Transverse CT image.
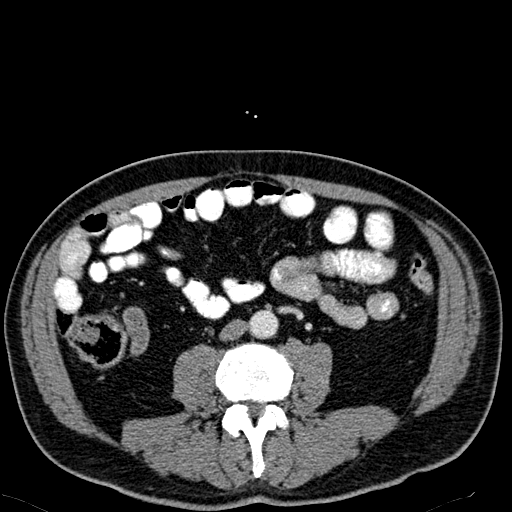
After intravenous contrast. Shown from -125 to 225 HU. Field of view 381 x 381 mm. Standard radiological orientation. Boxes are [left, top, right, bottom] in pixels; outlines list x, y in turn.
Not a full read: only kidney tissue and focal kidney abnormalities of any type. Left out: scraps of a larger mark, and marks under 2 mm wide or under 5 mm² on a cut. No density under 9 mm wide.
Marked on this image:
No kidney is on this slice, which lies less than 3 cm below the level of the kidneys.